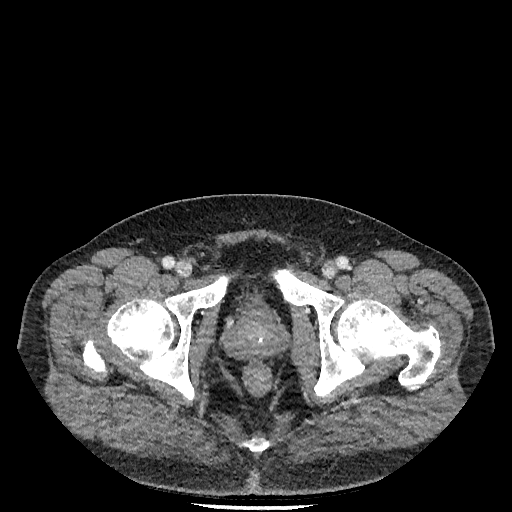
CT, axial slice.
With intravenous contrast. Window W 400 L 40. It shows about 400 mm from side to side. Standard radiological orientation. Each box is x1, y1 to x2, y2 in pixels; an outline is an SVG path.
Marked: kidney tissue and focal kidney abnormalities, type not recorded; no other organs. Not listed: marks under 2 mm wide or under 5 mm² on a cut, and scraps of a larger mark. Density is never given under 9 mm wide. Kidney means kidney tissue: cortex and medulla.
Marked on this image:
No kidney is on this slice, which lies about 17 cm below the level of the kidney.